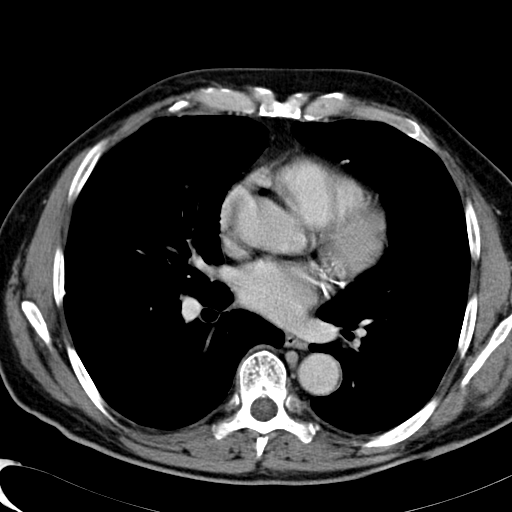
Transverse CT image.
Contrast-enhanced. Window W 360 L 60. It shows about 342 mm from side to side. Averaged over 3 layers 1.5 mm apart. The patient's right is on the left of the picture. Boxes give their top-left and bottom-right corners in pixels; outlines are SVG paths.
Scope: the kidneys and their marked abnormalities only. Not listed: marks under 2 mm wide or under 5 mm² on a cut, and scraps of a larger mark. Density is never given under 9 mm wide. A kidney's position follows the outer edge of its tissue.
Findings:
This slice is about 12 cm above the level of the kidneys and shows no kidney.